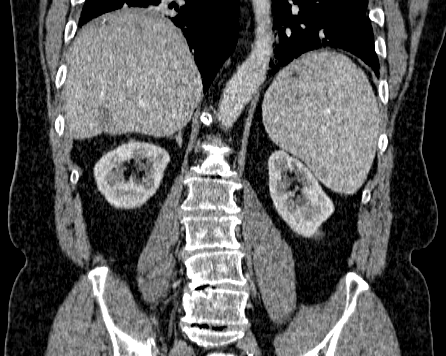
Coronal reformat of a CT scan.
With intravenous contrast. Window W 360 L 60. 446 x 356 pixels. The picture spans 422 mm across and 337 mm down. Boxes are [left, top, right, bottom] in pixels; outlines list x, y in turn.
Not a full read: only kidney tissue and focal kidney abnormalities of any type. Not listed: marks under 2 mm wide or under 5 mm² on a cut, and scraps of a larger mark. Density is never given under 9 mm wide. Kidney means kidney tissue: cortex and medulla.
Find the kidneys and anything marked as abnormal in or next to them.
The right renal parenchyma is at [93, 137, 172, 211]. Left kidney [266, 147, 336, 240].
- Left renal lesion, at [295, 219, 300, 224]; only its edge is cut here.
- Left renal lesion, at [315, 230, 323, 235]; only its edge is cut here.